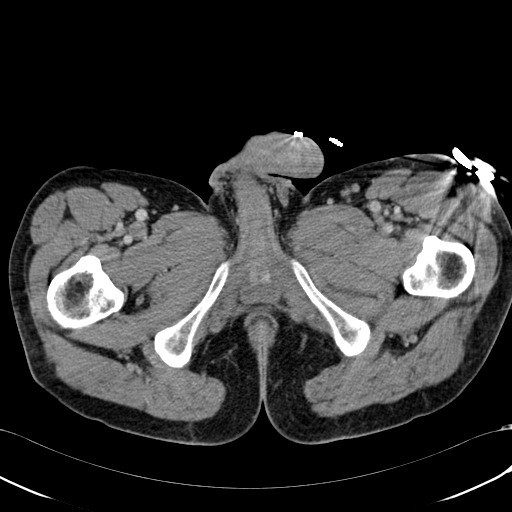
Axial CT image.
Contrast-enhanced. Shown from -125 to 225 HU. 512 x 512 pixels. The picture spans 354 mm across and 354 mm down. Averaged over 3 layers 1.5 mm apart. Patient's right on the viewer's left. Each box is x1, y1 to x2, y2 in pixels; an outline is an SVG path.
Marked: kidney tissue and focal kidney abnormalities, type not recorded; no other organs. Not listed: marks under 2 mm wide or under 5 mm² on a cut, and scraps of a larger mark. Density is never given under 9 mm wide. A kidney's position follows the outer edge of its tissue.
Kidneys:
The slice lies below the level of the kidneys, by roughly 23 cm; no kidney tissue is cut.